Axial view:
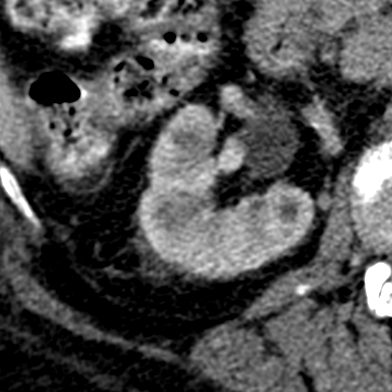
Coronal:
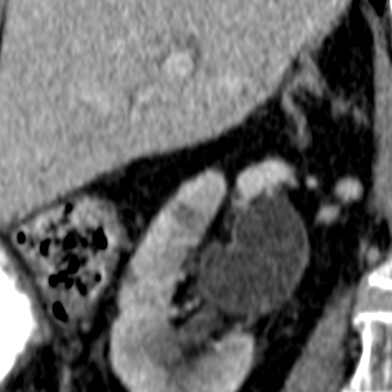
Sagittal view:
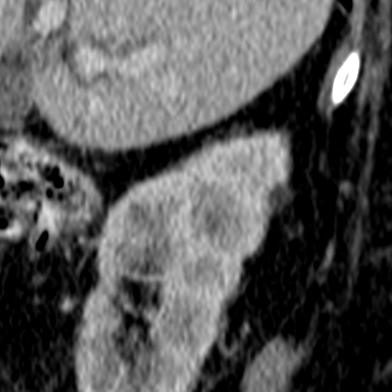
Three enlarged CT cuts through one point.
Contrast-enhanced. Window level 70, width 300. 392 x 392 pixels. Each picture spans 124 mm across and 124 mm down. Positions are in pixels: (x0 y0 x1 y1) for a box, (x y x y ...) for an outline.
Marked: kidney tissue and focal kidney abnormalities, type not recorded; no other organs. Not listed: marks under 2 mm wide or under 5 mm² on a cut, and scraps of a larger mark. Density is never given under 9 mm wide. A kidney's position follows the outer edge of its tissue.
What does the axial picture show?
Right kidney tissue: outline (189 106 203 106 204 112 214 125 214 150 211 155 216 165 216 174 209 196 215 202 225 202 229 205 233 205 238 202 253 202 278 187 294 187 304 192 310 198 313 205 313 217 310 222 310 227 272 265 259 268 251 273 241 273 237 276 198 276 186 268 179 268 173 265 166 258 158 255 143 235 143 230 140 226 140 208 143 205 145 188 148 185 150 158 155 150 161 131 171 119 182 113), cut through its interpolar region.
Right renal focal abnormality, outline (138 228 143 229 143 234 150 241 151 247 170 268 171 275 167 281 153 282 149 281 145 277 143 273 143 258 133 245 133 238); seen only at its margin on this cut. 8 mm focal abnormality of the right kidney, lateral part, at (153 200 180 229). The right kidney has a focal abnormality of 7 mm, anterior part, at (169 127 195 146). The right kidney has a focal abnormality of 10 mm, medial part, at (275 191 304 227).
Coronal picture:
Right kidney (107 165 257 391) (partly outside the picture).
The right kidney has a focal abnormality of 6 mm, at (171 203 195 220).
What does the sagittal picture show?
Right kidney tissue: outline (257 133 276 133 283 136 289 148 289 166 284 178 273 185 273 189 264 202 267 214 265 217 263 236 242 269 238 285 225 312 222 331 215 339 210 354 204 360 202 369 190 391 80 391 75 384 75 354 82 340 86 314 99 287 101 235 109 214 137 183 186 161 191 155 199 152 206 145 222 142 234 135) (cut off by the picture's edge).
Focal abnormality of the right kidney, at (72 333 84 348); seen only at its margin on this cut. Right renal focal abnormality, at (92 375 107 391); under 5 mm on this cut. Right renal focal abnormality, at (127 203 144 221); smaller than 5 mm in this plane. Focal abnormality of the right kidney, at (204 218 221 234); seen only at its margin on this cut. Focal abnormality of the right kidney, at (262 179 294 212); seen only at its margin on this cut.
Axial (169 127 195 146), coronal (171 203 195 220) and sagittal (127 203 144 221) show the same focal abnormality: right kidney, anterior interpolar region, 7 mm wide, 5 mm deep and 4 mm tall on these cuts.